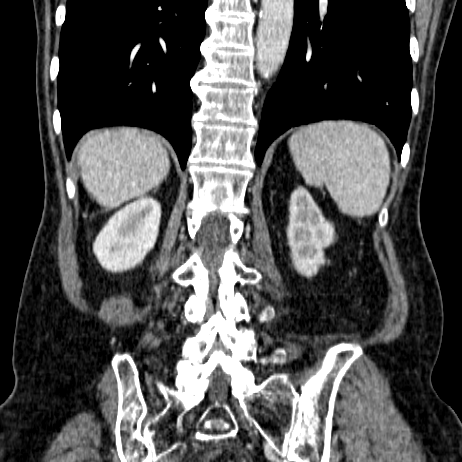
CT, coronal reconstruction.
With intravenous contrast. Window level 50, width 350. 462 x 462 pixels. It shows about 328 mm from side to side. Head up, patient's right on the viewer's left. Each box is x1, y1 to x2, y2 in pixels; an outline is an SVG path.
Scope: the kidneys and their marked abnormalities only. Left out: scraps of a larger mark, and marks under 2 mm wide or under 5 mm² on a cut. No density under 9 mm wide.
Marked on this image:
The right renal parenchyma is at x1=92 y1=194 x2=162 y2=272. The left renal parenchyma is at x1=285 y1=184 x2=337 y2=278.
No abnormality is recorded in either kidney on this cut.